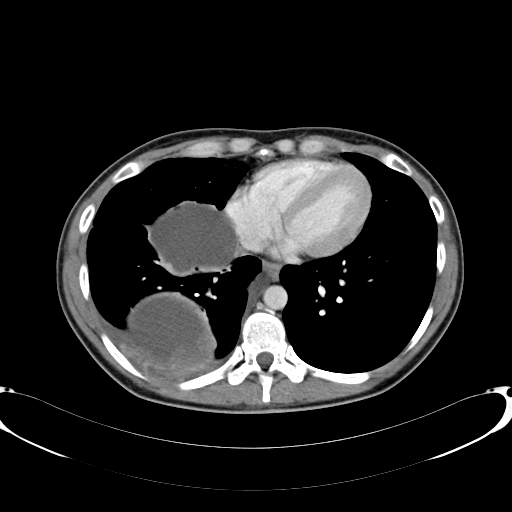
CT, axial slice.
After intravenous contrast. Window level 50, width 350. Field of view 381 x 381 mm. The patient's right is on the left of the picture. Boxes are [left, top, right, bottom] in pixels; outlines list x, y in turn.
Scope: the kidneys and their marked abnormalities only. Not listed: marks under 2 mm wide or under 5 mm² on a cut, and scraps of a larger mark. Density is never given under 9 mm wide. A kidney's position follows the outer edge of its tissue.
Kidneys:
No kidney is on this slice, which lies about 7 cm above the level of the kidneys.